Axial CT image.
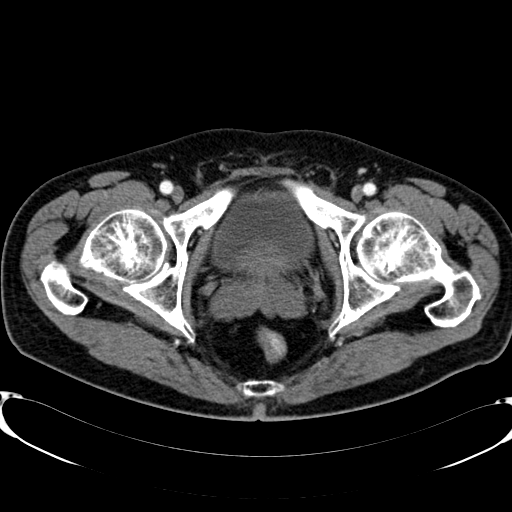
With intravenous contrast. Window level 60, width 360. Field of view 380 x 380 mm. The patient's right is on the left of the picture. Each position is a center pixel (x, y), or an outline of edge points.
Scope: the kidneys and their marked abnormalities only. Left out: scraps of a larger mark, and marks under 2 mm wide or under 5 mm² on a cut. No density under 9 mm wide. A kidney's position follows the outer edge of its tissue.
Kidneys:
No kidney is on this slice, which lies roughly 20 cm below the level of the kidneys.